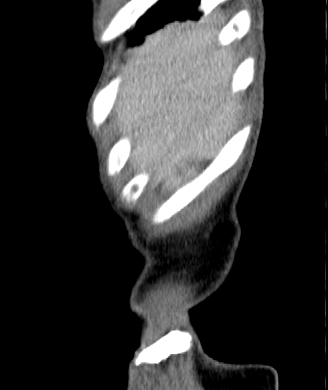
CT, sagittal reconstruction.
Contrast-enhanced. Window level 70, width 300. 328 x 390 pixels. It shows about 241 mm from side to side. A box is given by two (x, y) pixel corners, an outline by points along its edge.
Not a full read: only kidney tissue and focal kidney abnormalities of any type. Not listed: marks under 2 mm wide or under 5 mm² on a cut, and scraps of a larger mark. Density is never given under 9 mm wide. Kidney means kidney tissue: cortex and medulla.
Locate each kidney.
Right kidney tissue: outline (196, 164) (200, 164) (199, 168) (183, 184) (173, 188) (165, 188) (163, 186) (163, 179) (170, 172) (175, 171) (177, 169) (182, 169) (183, 171) (187, 167) (194, 166).
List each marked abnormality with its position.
No focal abnormality is marked in the right kidney on this image.